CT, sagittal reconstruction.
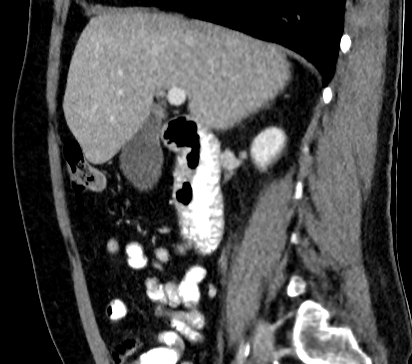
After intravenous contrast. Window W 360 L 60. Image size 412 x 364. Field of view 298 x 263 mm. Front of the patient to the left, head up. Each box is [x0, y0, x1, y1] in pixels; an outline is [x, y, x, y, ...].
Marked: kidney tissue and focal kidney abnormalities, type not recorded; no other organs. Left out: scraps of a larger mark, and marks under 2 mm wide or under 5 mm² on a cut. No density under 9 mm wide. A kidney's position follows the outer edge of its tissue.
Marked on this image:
Right kidney tissue: outline [274, 127, 279, 129, 283, 134, 284, 149, 270, 163, 267, 163, 264, 166, 260, 166, 252, 155, 251, 148, 254, 145, 258, 134, 260, 132, 267, 128].
The right kidney shows no marked abnormality here.